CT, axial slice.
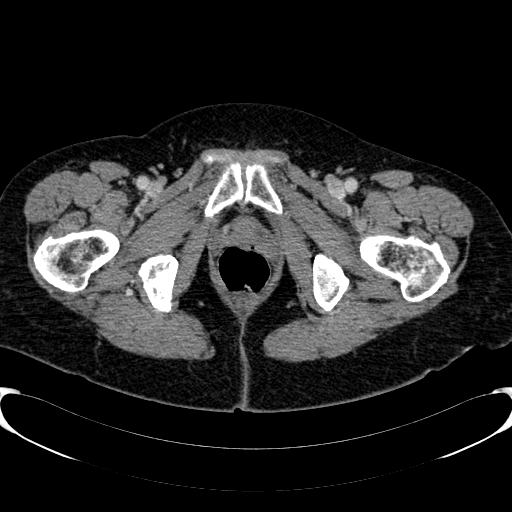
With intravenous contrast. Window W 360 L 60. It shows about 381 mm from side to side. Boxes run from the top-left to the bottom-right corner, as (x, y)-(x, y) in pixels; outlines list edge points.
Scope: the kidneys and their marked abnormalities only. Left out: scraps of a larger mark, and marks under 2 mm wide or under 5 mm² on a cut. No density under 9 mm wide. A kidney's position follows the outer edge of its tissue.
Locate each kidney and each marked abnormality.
No kidney is on this slice, which lies about 16 cm below the level of the kidneys.